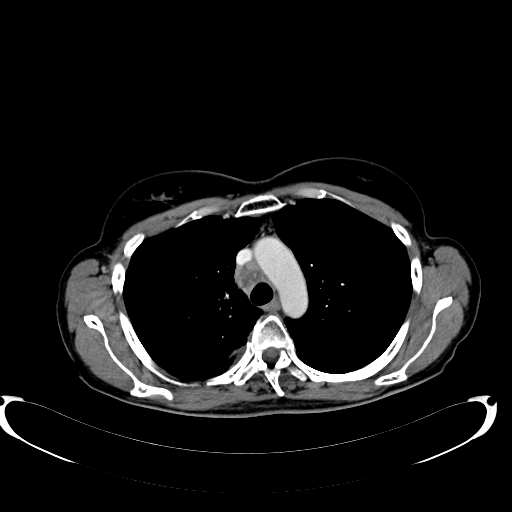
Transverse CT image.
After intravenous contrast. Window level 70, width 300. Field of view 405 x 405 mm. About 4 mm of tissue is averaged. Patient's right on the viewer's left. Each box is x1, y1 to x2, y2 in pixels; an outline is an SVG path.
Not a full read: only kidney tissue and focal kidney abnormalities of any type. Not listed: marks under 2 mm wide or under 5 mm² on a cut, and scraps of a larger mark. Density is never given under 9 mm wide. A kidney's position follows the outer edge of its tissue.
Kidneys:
The slice lies above the level of the kidney, by about 19 cm; no kidney tissue is cut.